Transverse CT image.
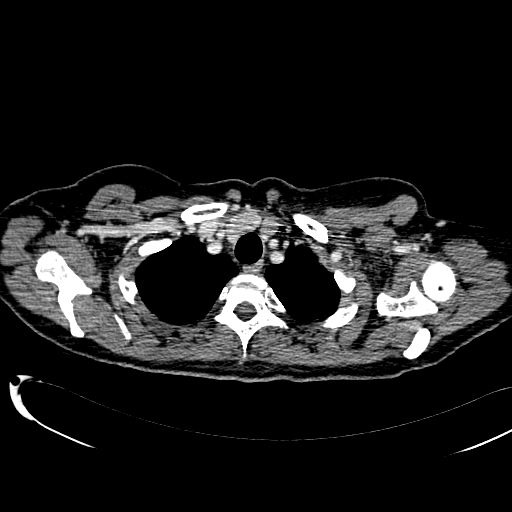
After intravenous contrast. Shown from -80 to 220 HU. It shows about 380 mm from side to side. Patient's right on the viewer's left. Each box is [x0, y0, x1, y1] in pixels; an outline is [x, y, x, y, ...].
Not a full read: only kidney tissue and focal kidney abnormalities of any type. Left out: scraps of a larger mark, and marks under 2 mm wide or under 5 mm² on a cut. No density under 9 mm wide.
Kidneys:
No kidney is on this slice, which lies roughly 23 cm above the level of the kidneys.